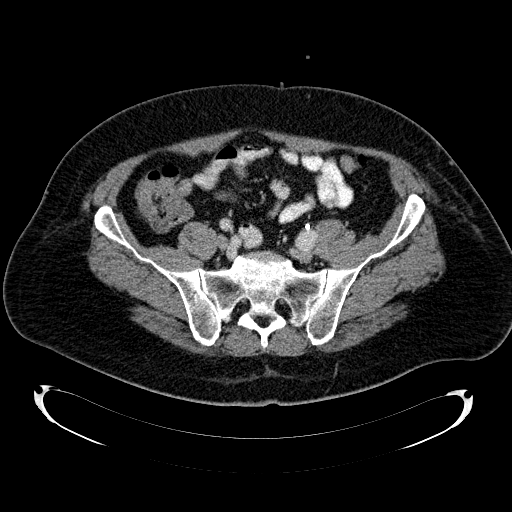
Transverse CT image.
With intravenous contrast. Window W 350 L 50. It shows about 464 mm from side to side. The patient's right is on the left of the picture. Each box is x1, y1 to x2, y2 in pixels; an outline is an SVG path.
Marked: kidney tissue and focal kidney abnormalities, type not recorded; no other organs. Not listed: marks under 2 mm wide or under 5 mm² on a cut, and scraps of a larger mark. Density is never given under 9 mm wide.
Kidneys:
No kidney is on this slice, which lies about 9 cm below the level of the kidneys.